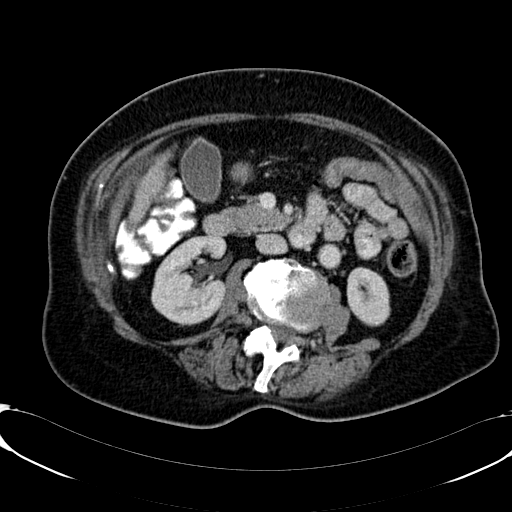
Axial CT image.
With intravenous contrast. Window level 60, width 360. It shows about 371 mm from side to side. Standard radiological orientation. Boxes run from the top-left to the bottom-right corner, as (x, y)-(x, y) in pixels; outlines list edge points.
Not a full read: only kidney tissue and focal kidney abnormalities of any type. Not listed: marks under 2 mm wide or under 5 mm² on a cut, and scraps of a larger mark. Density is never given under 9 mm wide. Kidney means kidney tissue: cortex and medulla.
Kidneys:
Right kidney (149, 235)-(229, 326), at the level of its mid portion. Left kidney (345, 266)-(392, 328); the slice crosses its lower pole.
No focal abnormality is marked in either kidney on this image.